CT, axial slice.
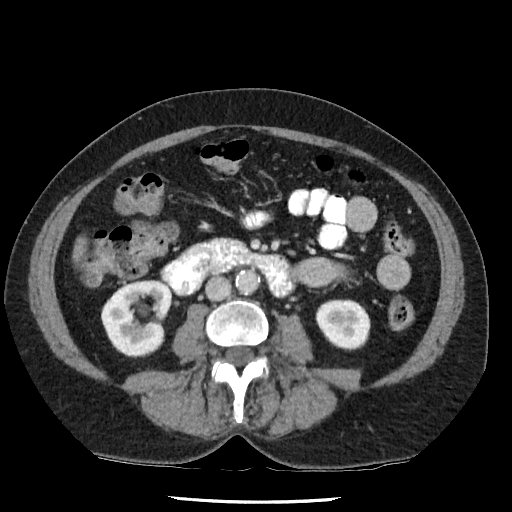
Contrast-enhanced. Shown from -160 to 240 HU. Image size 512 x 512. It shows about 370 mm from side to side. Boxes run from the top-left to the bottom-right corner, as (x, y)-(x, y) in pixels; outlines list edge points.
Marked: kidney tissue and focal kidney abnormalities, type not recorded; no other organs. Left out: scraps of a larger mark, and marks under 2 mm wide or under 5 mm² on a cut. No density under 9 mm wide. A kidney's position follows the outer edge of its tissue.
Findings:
The right renal parenchyma is at (100, 279)-(173, 358). The left renal parenchyma is at (315, 299)-(371, 351); the slice crosses its lower third.
No focal abnormality is marked in either kidney on this image.